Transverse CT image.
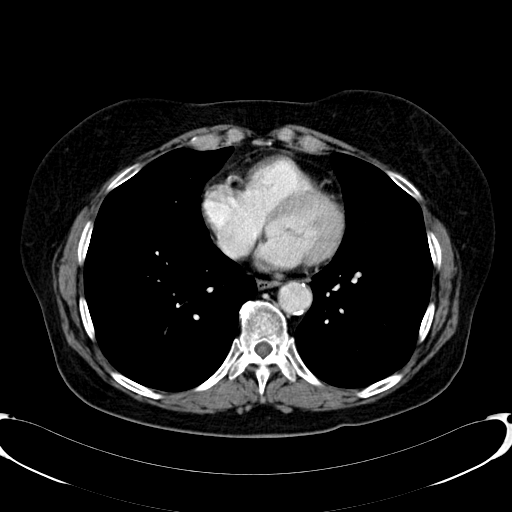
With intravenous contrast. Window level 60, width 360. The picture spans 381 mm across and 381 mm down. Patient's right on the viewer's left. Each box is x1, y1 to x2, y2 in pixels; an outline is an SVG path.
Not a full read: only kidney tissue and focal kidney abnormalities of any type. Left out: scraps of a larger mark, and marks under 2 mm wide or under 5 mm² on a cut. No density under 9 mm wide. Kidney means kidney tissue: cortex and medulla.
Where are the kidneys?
No kidney is on this slice, which lies about 8 cm above the level of the kidney.
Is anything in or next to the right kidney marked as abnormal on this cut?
No.
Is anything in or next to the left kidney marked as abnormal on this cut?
No.